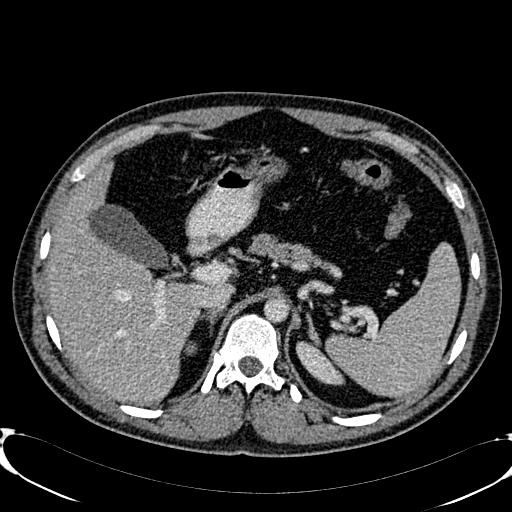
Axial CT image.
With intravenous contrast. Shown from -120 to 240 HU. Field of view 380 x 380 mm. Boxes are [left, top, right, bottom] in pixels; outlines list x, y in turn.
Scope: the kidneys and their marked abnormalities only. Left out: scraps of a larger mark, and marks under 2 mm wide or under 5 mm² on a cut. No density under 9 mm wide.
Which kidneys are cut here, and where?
Right kidney [184, 338, 199, 356]. Left kidney tissue: outline [300, 342, 303, 342, 304, 344, 313, 345, 315, 348, 317, 348, 337, 369, 337, 371, 344, 379, 344, 384, 335, 385, 323, 383, 322, 381, 318, 380, 316, 377, 311, 375, 307, 371, 305, 366, 302, 364, 298, 356, 298, 345], at the level of its upper pole.
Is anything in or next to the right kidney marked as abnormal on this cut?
No. The right kidney shows no marked focal abnormality here.
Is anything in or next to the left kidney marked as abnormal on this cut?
No. No focal abnormality is recorded in the left kidney on this cut.